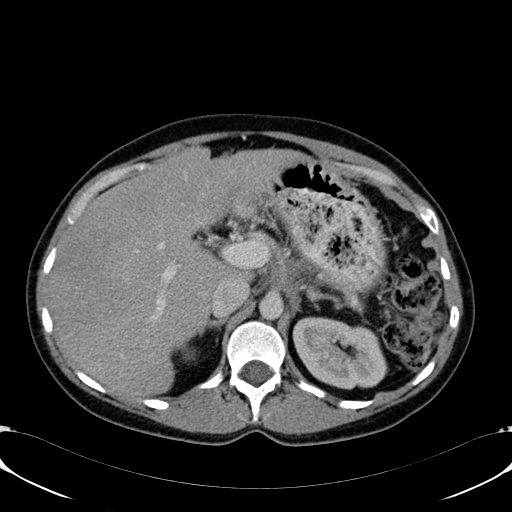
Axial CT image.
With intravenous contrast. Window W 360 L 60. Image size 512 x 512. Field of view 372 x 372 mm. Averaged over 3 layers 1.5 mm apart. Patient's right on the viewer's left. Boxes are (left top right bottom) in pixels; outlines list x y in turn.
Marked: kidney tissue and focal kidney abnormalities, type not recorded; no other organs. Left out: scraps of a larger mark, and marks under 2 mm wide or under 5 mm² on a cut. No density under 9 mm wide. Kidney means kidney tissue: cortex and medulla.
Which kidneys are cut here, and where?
The right renal parenchyma is at (183 351 194 363). Left kidney tissue: outline (305 318 325 318 328 320 335 320 341 322 349 328 358 327 374 334 380 341 382 354 388 365 387 377 383 381 376 384 375 386 361 386 353 387 351 389 340 389 325 381 316 378 302 361 292 339 292 332 294 327).
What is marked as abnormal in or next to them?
No lesion is recorded in either kidney on this cut.